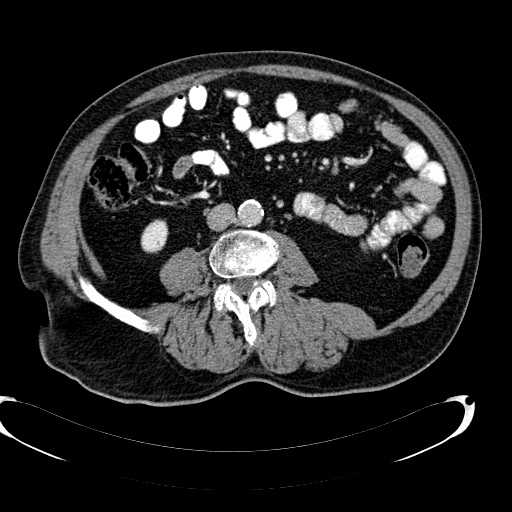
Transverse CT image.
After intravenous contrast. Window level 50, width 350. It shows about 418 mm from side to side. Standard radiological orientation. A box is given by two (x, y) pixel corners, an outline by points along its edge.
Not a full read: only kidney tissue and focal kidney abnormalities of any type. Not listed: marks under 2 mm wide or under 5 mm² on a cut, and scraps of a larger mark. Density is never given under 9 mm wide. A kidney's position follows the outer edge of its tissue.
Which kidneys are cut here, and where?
The right renal parenchyma is at (140, 217)-(170, 254), cut through its lower pole. This cut lies at the very end of the left kidney.
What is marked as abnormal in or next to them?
Abnormality of the right kidney, at (156, 240)-(161, 246); smaller than 5 mm in this plane.